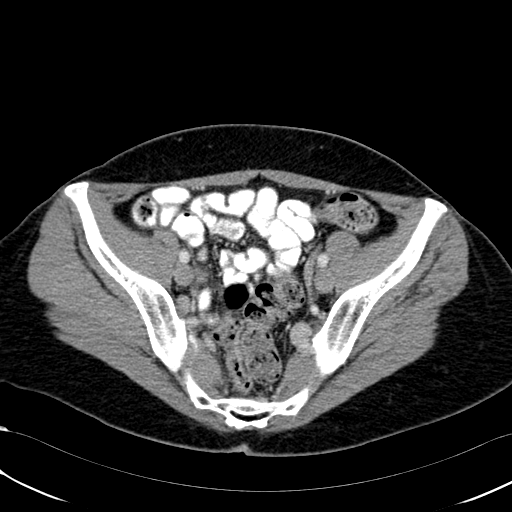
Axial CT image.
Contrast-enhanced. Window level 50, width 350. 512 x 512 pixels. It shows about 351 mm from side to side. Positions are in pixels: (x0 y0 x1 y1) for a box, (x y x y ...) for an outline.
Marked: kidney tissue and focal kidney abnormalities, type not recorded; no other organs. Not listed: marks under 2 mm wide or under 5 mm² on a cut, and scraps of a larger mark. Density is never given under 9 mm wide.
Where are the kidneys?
No kidney is on this slice, which lies roughly 11 cm below the level of the kidneys.
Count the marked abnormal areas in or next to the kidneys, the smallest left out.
None.